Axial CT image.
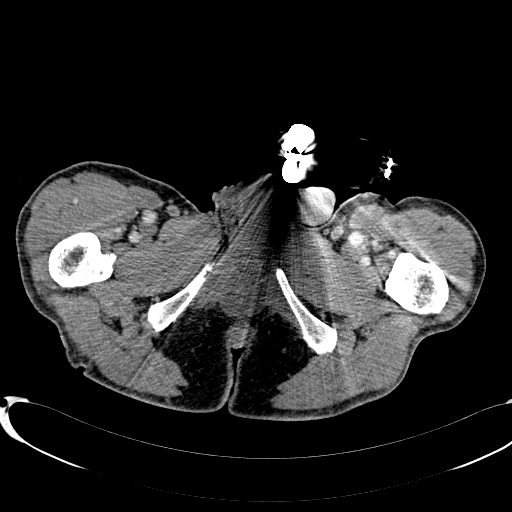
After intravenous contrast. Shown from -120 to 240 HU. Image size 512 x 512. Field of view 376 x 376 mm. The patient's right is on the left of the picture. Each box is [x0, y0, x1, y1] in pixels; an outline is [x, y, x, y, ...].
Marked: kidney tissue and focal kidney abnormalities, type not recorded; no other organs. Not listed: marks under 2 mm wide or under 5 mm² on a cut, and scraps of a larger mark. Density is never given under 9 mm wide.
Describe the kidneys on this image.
This slice is about 25 cm below the level of the kidneys and shows no kidney.